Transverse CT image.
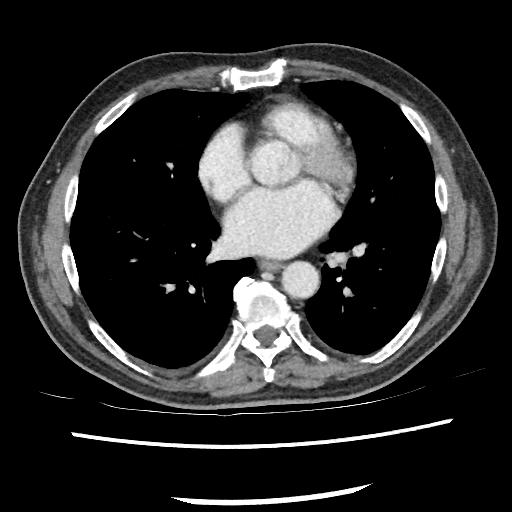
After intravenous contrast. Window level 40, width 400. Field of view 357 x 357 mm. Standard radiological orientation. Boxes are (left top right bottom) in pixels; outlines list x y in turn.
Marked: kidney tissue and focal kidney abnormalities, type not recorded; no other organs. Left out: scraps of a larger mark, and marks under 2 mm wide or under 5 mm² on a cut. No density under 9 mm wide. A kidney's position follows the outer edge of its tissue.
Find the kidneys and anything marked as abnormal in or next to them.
This slice is roughly 10 cm above the level of the kidneys and shows no kidney.